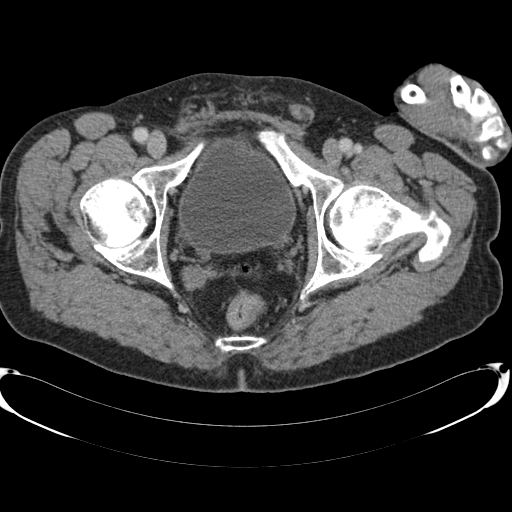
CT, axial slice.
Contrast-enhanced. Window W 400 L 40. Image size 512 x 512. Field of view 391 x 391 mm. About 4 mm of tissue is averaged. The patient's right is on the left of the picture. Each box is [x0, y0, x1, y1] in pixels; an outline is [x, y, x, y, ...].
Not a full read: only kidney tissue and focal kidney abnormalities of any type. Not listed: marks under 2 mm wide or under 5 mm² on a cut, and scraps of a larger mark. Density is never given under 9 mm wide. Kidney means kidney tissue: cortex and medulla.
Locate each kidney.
The slice lies below the level of the kidneys, by about 17 cm; no kidney tissue is cut.
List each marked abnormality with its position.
None.